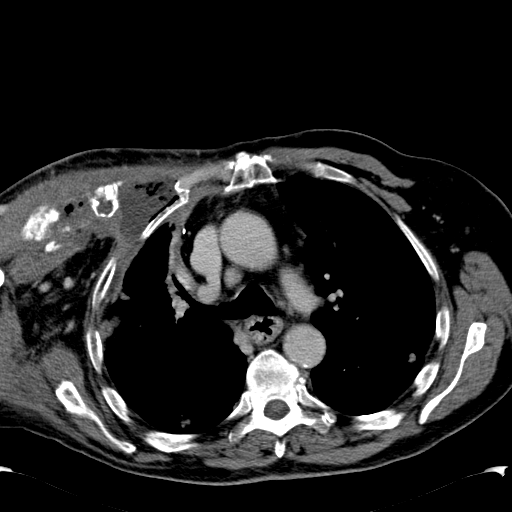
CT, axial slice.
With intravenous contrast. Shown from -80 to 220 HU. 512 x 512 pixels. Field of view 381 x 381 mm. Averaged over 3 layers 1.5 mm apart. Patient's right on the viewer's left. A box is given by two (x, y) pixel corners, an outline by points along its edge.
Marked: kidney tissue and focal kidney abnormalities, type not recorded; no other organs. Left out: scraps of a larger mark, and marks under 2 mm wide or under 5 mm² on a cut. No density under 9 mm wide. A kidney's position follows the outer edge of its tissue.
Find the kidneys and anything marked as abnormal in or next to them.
The slice lies above the level of the kidneys, by about 17 cm; no kidney tissue is cut.